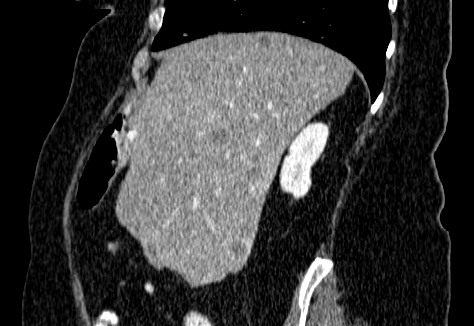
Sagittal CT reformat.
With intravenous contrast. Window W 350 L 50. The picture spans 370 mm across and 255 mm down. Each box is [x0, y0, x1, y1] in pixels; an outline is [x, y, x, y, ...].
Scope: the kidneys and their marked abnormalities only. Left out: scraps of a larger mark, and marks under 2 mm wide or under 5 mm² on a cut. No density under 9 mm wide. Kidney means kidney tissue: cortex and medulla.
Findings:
The right renal parenchyma is at [280, 123, 330, 197].
No abnormality is recorded in the right kidney on this cut.